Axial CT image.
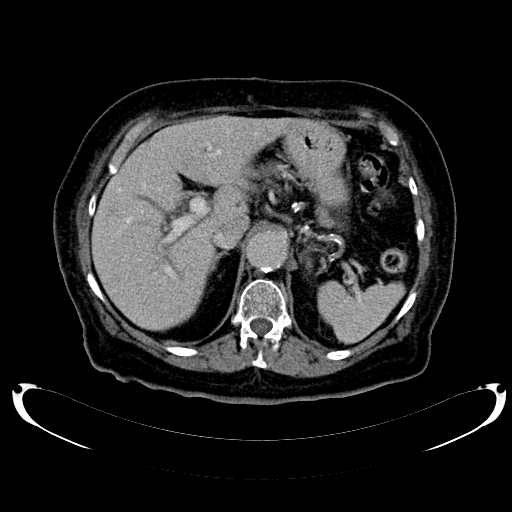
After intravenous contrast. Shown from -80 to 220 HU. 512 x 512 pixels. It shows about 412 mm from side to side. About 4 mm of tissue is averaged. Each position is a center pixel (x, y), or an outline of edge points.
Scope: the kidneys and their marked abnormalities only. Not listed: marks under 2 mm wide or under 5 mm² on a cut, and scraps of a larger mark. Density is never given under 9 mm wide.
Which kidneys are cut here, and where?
The slice lies above the level of the kidneys, by less than 3 cm; no kidney tissue is cut.
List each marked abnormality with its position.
None.